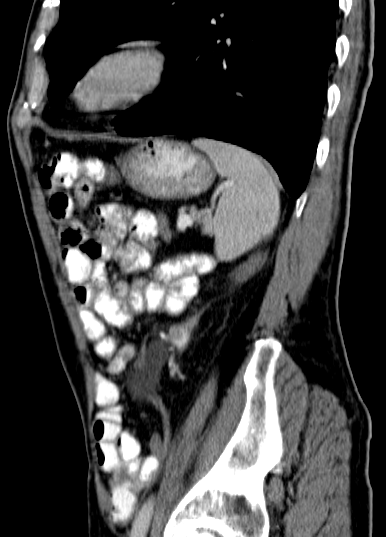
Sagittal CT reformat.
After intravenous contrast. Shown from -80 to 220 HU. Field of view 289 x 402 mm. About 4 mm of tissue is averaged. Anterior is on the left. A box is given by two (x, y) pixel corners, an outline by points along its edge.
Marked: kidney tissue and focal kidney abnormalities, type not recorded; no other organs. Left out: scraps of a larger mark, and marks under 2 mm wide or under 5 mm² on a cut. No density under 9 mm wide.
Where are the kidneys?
Left kidney (167, 324)-(192, 350).
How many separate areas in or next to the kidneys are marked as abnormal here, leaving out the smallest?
None.
No focal abnormality is marked in the left kidney on this image.